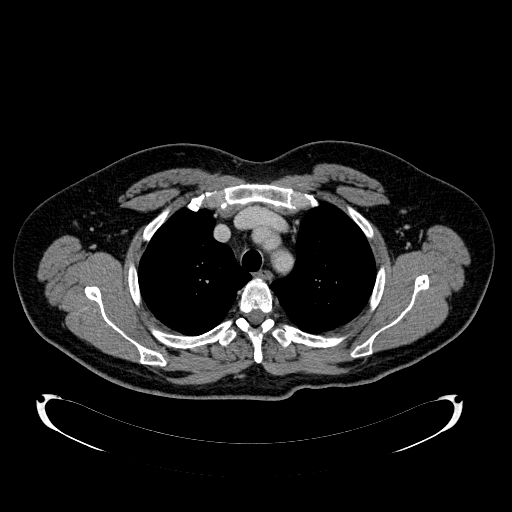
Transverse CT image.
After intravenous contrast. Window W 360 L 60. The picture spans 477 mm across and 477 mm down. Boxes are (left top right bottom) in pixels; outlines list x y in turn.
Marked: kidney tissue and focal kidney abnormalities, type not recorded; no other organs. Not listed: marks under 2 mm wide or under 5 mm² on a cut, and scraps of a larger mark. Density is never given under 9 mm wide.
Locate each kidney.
No kidney is on this slice, which lies roughly 21 cm above the level of the kidneys.
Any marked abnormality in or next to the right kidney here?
No.
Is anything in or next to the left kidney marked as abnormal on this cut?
No.